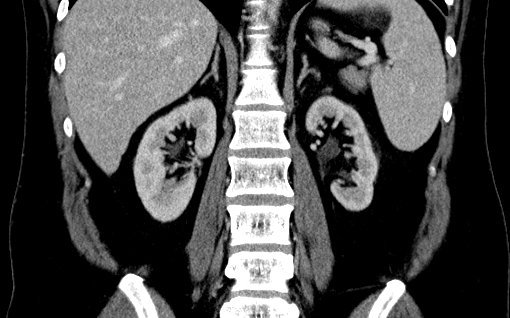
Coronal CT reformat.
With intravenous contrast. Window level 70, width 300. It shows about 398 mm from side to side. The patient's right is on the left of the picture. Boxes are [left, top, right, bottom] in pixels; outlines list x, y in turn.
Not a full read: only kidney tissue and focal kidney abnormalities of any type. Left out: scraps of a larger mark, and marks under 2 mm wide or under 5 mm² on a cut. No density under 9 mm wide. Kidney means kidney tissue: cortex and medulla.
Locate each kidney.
Right kidney tissue: [132, 96, 218, 224]. Left kidney tissue: [304, 94, 380, 213].
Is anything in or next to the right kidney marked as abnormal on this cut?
No. No abnormality is recorded in the right kidney on this cut.
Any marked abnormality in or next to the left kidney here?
No. The left kidney shows no marked abnormality here.